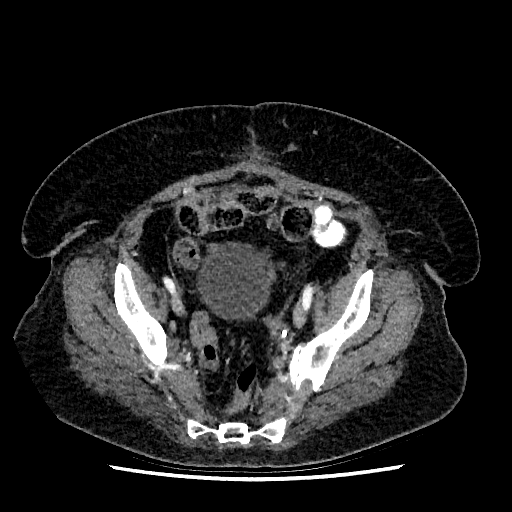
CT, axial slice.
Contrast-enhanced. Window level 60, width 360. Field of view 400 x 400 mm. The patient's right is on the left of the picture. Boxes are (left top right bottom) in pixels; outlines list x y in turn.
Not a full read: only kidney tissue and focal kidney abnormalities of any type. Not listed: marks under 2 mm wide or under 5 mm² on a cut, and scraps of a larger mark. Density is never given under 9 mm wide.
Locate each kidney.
This slice is roughly 9 cm below the level of the kidneys and shows no kidney.
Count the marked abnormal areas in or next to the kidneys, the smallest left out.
None.